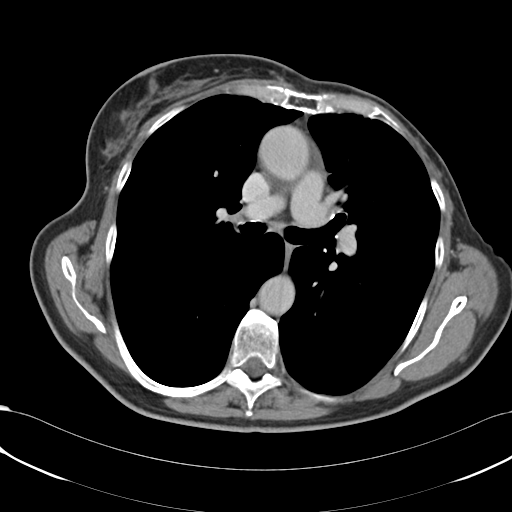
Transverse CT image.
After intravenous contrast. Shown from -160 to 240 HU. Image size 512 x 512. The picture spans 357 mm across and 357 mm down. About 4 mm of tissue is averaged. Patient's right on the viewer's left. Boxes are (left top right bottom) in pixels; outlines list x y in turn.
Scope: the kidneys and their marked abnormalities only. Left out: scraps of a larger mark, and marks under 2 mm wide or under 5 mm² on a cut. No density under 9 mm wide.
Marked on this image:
No kidney is on this slice, which lies roughly 18 cm above the level of the kidneys.